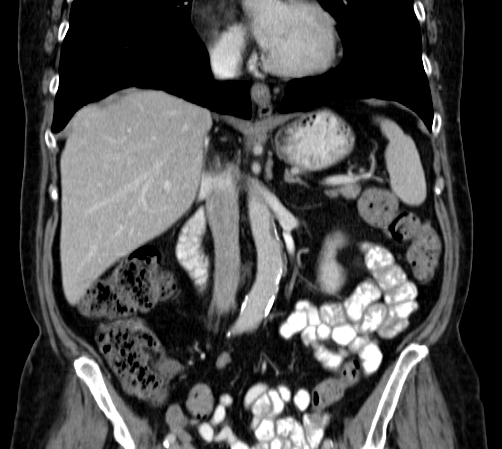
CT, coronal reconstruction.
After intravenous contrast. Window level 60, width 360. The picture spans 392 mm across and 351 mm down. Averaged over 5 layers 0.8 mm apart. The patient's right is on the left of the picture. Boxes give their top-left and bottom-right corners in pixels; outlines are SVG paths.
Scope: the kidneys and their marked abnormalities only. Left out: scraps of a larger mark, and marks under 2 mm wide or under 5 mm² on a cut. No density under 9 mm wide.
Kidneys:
The right kidney is not seen on this cut. The left renal parenchyma is at x1=318 y1=236 x2=343 y2=294.
The left kidney shows no marked focal abnormality here.